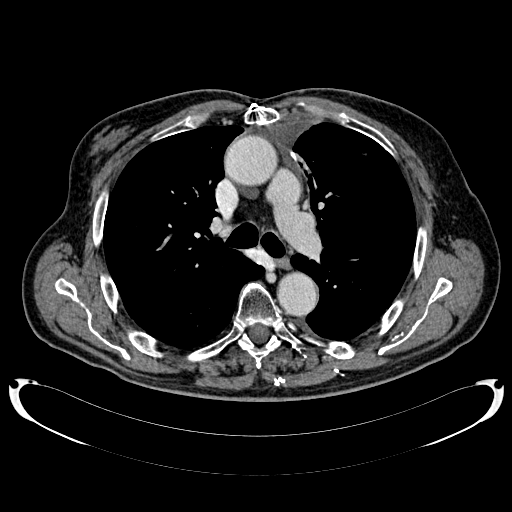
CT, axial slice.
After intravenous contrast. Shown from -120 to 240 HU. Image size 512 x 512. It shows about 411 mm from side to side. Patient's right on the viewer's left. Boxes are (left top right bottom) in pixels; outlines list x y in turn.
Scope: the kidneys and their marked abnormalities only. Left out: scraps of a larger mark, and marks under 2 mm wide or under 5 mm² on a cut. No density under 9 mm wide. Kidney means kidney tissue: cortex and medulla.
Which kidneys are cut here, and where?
This slice is roughly 17 cm above the level of the kidneys and shows no kidney.
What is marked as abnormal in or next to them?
None.